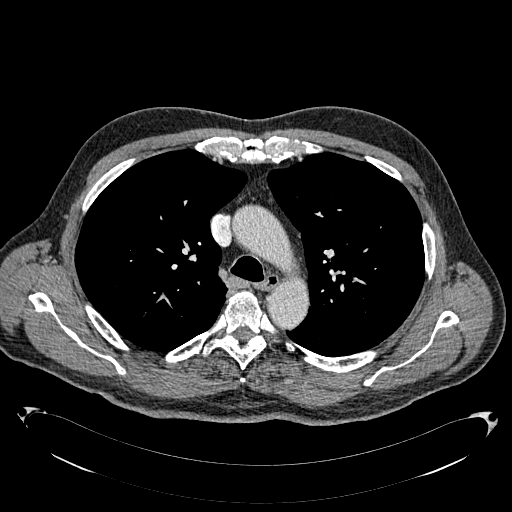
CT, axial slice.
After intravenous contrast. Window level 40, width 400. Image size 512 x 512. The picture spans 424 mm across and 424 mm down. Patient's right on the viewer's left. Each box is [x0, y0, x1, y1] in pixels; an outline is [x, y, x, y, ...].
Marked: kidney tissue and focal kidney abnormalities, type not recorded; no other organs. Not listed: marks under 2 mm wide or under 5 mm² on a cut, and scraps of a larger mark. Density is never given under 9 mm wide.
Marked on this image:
No kidney is on this slice, which lies roughly 19 cm above the level of the kidney.